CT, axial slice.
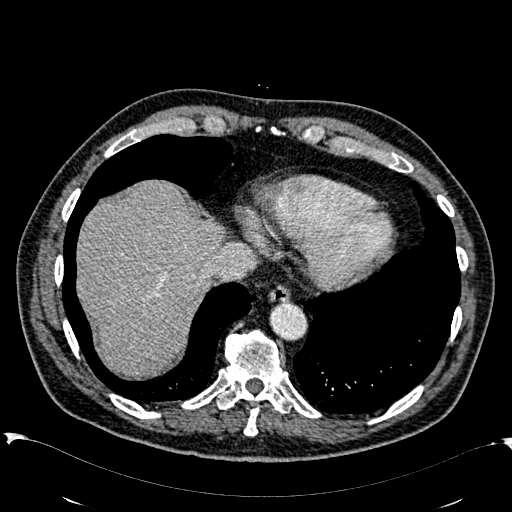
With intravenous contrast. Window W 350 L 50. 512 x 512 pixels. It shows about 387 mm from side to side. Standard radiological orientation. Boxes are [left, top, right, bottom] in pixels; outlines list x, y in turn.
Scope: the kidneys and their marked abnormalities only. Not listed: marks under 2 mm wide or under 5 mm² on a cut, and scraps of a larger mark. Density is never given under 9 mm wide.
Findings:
This slice is roughly 4 cm above the level of the kidneys and shows no kidney.